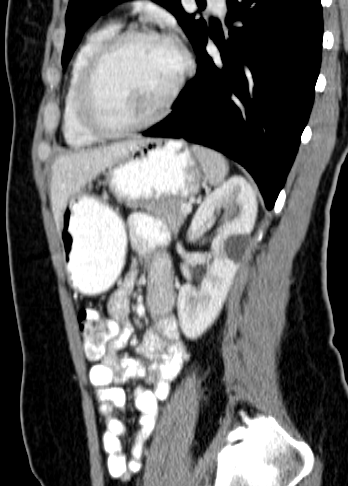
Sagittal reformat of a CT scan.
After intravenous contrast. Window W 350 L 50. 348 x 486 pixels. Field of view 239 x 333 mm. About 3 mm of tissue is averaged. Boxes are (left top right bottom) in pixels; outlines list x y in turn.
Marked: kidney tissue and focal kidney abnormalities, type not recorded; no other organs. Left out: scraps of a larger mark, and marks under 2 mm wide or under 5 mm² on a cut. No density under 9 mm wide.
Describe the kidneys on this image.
Left kidney tissue: outline (235 176 244 177 247 181 252 183 257 198 257 217 252 232 250 234 233 233 224 240 225 251 228 257 236 265 238 265 238 269 234 274 229 286 223 307 215 321 202 335 194 339 190 339 183 334 178 323 178 291 184 284 191 284 196 287 199 287 203 282 216 254 214 243 218 228 230 223 239 214 239 208 237 208 237 214 234 215 225 215 224 209 222 208 219 212 216 213 218 216 216 218 215 225 201 236 189 236 191 229 191 219 194 212 214 190 226 180).
| Finding and side | Description | Size on this cut | Attenuation | Position |
|---|---|---|---|---|
| focal abnormality, left kidney | posterior part | 23 x 18 mm | mean about 10 HU, darker than the nearby kidney tissue (about 160 HU) | (223 232 252 266) |